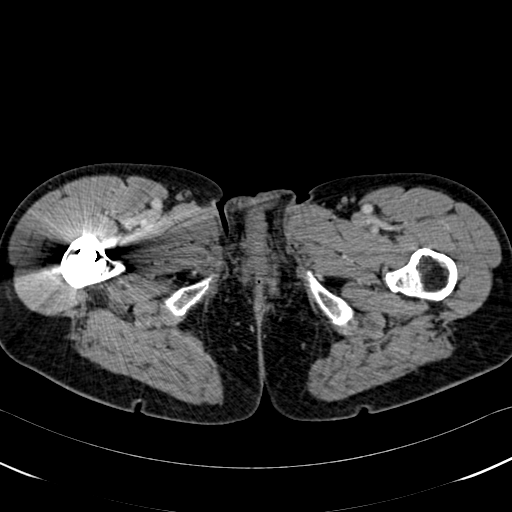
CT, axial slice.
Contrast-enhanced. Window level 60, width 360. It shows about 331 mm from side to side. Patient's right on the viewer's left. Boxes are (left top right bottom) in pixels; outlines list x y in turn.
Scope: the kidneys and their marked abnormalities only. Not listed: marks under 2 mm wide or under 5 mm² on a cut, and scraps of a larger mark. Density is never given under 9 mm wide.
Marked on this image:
The slice lies below the level of the kidneys, by roughly 17 cm; no kidney tissue is cut.